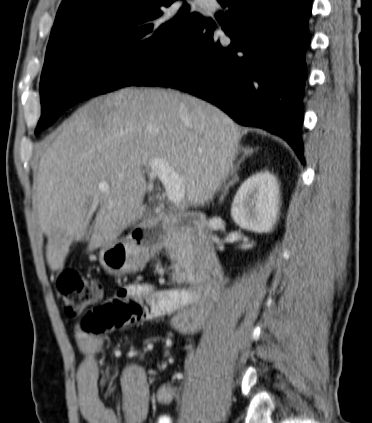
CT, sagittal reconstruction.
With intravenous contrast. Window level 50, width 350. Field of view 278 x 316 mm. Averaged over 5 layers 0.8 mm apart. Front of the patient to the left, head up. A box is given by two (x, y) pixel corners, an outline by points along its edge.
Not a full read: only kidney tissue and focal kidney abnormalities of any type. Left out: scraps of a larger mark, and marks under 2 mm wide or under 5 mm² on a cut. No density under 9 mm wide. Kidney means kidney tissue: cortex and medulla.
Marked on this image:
Right kidney tissue: (230, 169)-(283, 235).
The right kidney shows no marked focal lesion here.